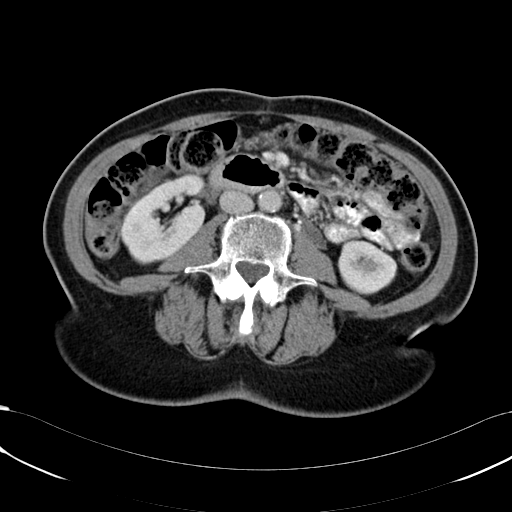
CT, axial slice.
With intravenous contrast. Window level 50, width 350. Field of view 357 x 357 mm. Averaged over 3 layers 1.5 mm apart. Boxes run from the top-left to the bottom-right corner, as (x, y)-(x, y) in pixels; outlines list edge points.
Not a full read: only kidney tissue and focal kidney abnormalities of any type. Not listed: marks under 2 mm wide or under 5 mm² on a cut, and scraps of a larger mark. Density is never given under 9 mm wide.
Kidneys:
Right kidney tissue: (120, 174)-(207, 264), cut through its mid portion. Left kidney tissue: (336, 239)-(398, 296); the slice crosses its lower pole.
No focal abnormality is marked in either kidney on this image.